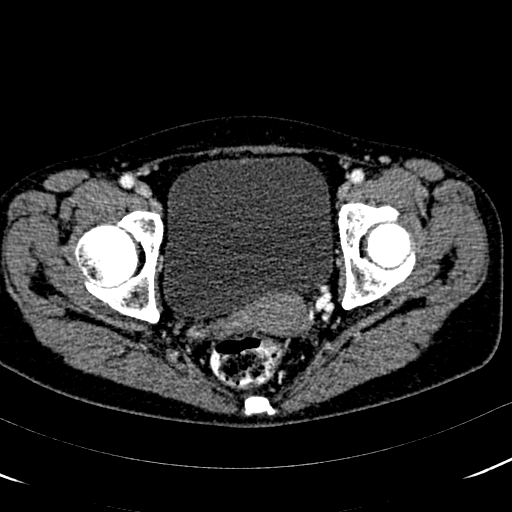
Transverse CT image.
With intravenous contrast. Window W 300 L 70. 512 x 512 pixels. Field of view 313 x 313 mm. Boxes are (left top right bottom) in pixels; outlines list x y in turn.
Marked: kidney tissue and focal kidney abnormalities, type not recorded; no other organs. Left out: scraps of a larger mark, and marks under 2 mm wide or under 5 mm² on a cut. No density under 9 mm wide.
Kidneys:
The slice lies below the level of the kidneys, by roughly 16 cm; no kidney tissue is cut.